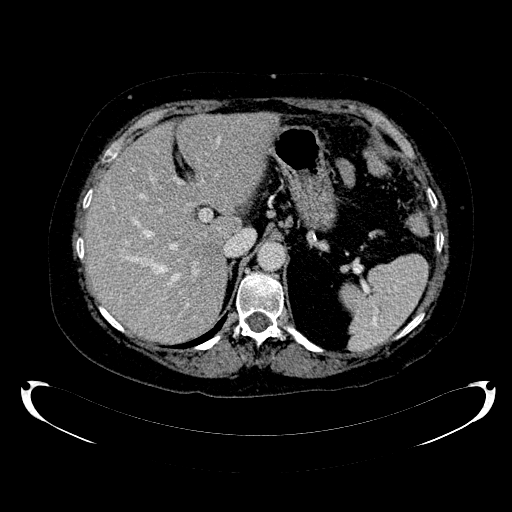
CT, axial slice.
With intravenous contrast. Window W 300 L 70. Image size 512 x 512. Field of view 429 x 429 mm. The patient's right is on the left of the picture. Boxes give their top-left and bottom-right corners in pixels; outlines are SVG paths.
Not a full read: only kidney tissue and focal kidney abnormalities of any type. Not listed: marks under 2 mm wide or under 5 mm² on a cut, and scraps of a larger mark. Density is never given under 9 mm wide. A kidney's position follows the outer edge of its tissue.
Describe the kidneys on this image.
The slice lies above the level of the kidney, by less than 3 cm; no kidney tissue is cut.